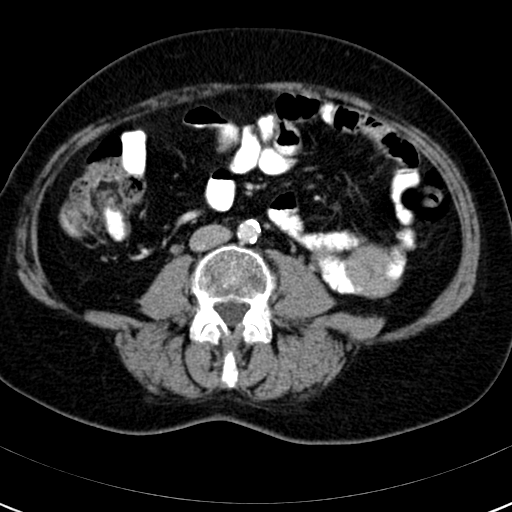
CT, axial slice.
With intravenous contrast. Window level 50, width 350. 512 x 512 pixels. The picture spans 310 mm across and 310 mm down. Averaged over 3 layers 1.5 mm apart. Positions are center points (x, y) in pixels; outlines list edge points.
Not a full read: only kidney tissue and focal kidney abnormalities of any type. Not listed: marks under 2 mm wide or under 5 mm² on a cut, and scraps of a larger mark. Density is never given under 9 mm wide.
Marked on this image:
The slice lies below the level of the kidneys, by about 3 cm; no kidney tissue is cut.